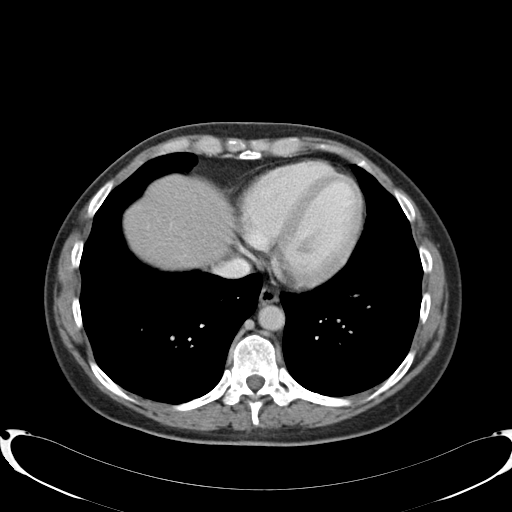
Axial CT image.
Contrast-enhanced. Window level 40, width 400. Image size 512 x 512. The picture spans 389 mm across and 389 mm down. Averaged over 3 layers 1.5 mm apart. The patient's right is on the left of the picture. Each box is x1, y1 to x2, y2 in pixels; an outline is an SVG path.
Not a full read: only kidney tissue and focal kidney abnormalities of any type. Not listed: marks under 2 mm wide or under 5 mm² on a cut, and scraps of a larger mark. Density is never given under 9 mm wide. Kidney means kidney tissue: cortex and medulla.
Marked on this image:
The slice lies above the level of the kidneys, by roughly 6 cm; no kidney tissue is cut.